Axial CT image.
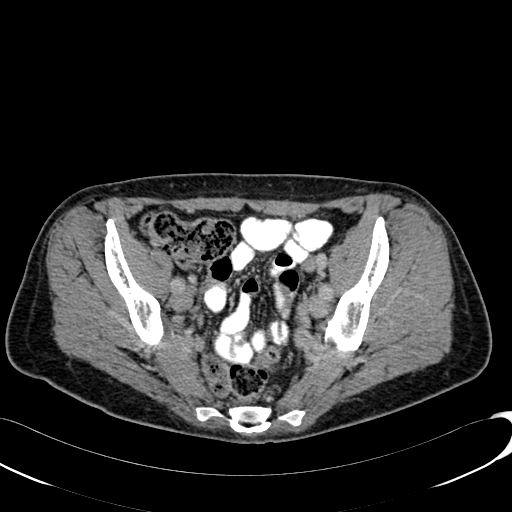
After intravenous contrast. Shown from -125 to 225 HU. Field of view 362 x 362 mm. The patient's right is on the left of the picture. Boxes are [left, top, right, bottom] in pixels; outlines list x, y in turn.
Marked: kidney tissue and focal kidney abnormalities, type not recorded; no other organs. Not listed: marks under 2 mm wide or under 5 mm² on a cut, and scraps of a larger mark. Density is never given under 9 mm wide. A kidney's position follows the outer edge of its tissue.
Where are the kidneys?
No kidney is on this slice, which lies about 12 cm below the level of the kidneys.
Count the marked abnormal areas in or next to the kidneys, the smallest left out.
None.